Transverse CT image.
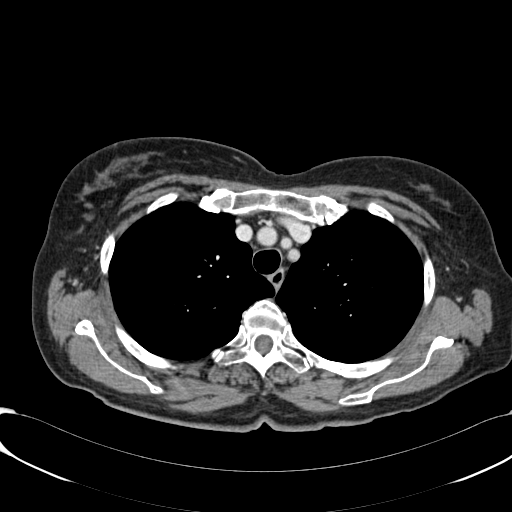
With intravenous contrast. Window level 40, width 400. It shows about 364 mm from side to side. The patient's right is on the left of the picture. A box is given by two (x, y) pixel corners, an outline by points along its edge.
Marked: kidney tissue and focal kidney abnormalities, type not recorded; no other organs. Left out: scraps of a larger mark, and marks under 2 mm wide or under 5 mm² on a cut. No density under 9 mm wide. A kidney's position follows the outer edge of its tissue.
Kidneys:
No kidney is on this slice, which lies about 23 cm above the level of the kidneys.